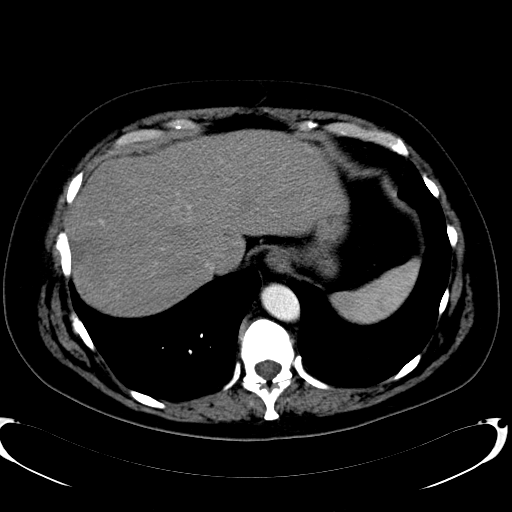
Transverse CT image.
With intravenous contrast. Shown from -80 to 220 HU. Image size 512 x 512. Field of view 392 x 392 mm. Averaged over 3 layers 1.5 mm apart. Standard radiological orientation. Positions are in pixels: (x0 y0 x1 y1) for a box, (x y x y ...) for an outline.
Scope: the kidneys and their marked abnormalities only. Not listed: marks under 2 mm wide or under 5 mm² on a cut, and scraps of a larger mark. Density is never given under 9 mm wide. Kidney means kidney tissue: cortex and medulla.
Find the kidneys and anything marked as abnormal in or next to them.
The slice lies above the level of the kidneys, by roughly 6 cm; no kidney tissue is cut.